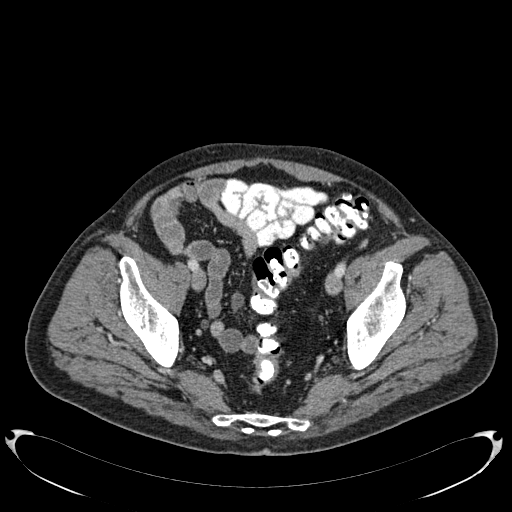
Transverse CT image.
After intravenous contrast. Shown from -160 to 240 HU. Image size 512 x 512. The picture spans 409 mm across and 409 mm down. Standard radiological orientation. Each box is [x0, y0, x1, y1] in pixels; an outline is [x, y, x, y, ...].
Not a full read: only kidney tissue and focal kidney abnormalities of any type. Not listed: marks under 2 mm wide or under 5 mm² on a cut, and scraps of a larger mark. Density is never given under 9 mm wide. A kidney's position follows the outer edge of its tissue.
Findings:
No kidney is on this slice, which lies roughly 13 cm below the level of the kidneys.